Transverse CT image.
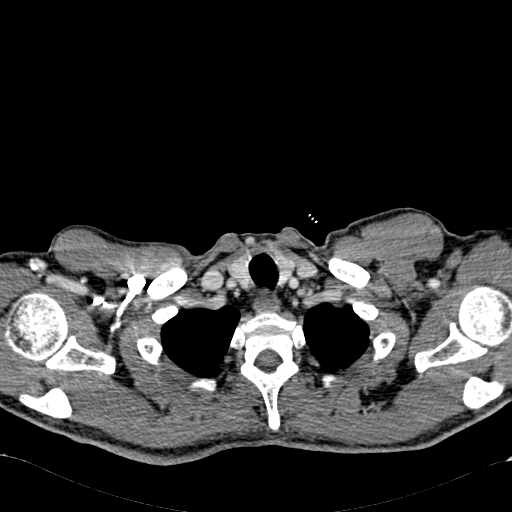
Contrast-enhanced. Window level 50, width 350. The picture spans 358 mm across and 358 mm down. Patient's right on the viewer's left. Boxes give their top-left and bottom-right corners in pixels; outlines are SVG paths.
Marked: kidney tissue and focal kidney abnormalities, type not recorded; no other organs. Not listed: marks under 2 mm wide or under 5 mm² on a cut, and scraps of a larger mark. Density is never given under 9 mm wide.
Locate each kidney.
This slice is about 26 cm above the level of the kidney and shows no kidney.
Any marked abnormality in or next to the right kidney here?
No.
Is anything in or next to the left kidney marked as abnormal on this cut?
No.